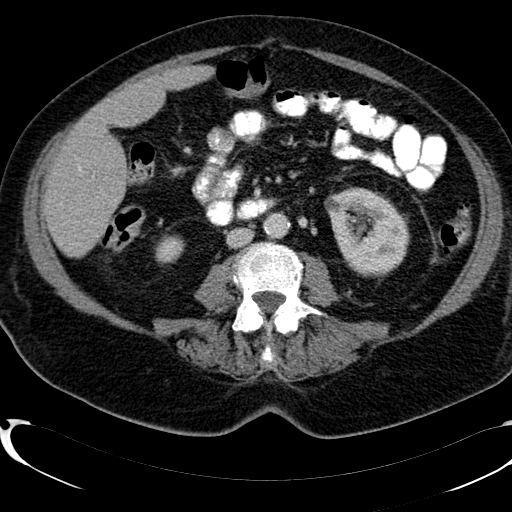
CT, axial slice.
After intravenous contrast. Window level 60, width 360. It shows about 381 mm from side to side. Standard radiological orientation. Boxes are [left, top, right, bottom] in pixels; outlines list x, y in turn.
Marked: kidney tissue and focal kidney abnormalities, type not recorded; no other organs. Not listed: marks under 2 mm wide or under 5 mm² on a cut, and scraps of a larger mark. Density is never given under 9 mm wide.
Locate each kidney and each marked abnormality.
Right kidney tissue: [155, 233, 186, 265], at the level of its lower pole. Left kidney tissue: outline [351, 188, 367, 189, 368, 191, 374, 192, 375, 194, 382, 196, 398, 211, 398, 213, 406, 222, 407, 227, 409, 228, 410, 242, 409, 246, 407, 247, 406, 255, 404, 256, 403, 261, 395, 269, 389, 271, 386, 274, 361, 274, 358, 271, 352, 269, 349, 266, 349, 264, 345, 261, 344, 256, 341, 253, 339, 244, 336, 241, 335, 232, 333, 231, 331, 217, 329, 216, 329, 212, 339, 212, 340, 205, 338, 202, 330, 196, 339, 194, 340, 192, 346, 191, 347, 189].
The left kidney has an abnormality of 1.5 x 1.0 cm, anteromedial part, at [323, 196, 341, 214]; about 25 HU inside, lower than the kidney tissue beside it (about 115 HU).
The right kidney shows no marked abnormality here.